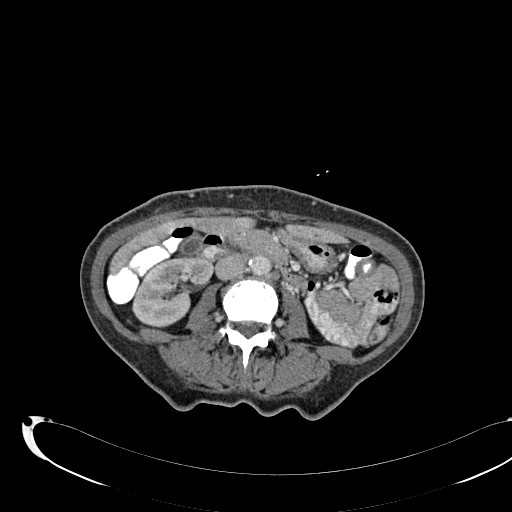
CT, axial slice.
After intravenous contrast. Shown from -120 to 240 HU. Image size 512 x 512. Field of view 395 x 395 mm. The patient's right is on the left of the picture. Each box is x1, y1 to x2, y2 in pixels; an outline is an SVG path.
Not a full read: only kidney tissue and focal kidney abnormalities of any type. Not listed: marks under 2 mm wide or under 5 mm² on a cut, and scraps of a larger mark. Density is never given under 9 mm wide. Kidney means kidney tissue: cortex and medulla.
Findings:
Right kidney tissue: x1=131 y1=256 x2=215 y2=329. No left kidney on this image.
No focal abnormality is marked in the right kidney on this image.